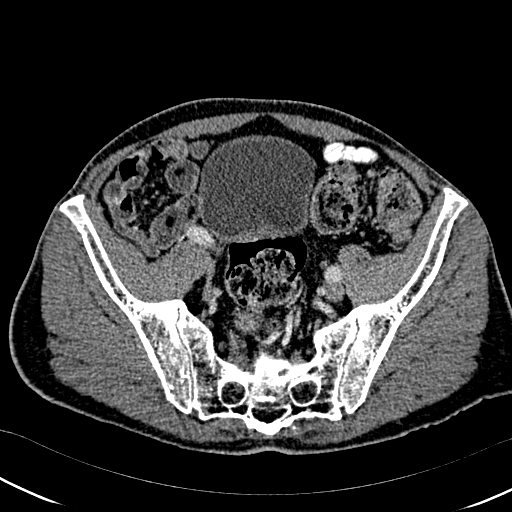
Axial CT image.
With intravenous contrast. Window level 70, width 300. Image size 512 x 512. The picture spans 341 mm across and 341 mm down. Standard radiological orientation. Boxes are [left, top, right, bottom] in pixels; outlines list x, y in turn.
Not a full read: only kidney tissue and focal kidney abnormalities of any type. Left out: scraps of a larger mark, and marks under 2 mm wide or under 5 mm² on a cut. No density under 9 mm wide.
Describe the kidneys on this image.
This slice is roughly 11 cm below the level of the kidneys and shows no kidney.